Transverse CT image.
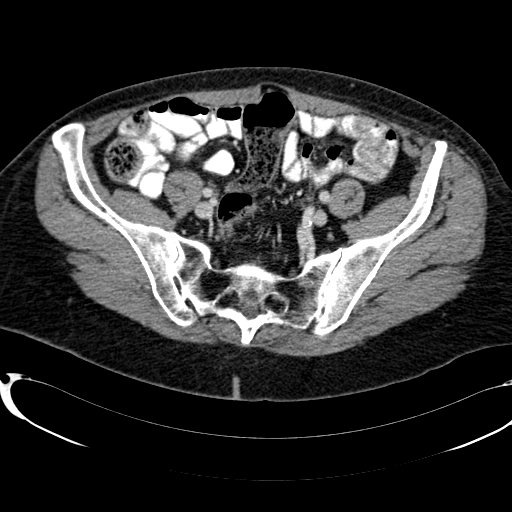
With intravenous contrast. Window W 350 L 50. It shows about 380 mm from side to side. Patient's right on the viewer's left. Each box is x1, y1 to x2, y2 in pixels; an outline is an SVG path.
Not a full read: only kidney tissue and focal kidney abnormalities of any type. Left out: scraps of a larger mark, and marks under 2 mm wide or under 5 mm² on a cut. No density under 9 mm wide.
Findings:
The slice lies below the level of the kidneys, by about 5 cm; no kidney tissue is cut.